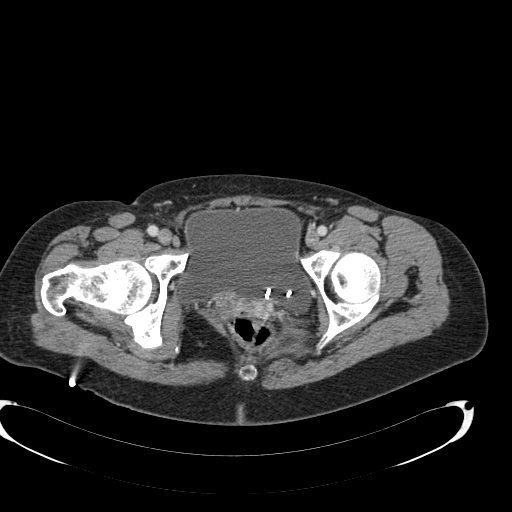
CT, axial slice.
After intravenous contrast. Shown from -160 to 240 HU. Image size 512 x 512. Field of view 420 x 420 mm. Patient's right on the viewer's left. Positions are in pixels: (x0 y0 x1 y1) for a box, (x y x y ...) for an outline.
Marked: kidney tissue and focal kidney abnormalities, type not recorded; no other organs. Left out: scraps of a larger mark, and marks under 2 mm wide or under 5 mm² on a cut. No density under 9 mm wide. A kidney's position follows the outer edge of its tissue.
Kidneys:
No kidney is on this slice, which lies about 18 cm below the level of the kidneys.